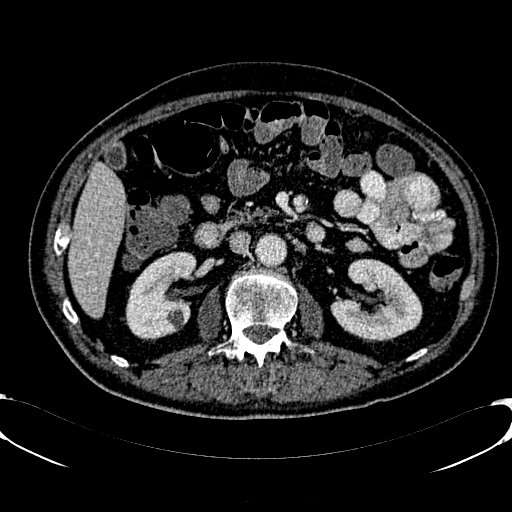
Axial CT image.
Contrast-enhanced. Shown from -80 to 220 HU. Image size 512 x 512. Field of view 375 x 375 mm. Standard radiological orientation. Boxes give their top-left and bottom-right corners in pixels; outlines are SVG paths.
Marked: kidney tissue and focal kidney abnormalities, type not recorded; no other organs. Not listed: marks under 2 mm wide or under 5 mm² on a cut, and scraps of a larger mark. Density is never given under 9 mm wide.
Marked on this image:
Right kidney tissue: outline M178 252H189L192 254L196 259L195 269L188 276H177L172 278L165 286L164 289L167 297L170 300L180 303L184 302L189 305L190 314L188 320L184 322L183 312L179 308H177L172 310L167 317V319L177 328L175 332L164 336H155L148 338L138 337L134 335L129 330L126 318V309L134 283L141 273L153 262L167 255Z; the slice crosses its mid portion. Left kidney tissue: outline M362 259L377 260L390 266L412 289L423 307L421 322L414 330L390 340L366 339L354 335L345 330L337 322L331 310L334 301L340 299H351L361 304L362 308L367 312L375 311L378 308V304L383 303L384 301L378 287L374 286L369 282L353 281L348 274V267L350 264L356 260Z, at the level of its mid portion.
16 x 12 mm lesion of the right kidney, posteromedial part, at x1=166 y1=307 x2=185 y2=330; mean about 15 HU, lower than the kidney tissue beside it (about 140 HU).
No focal abnormality is marked in the left kidney on this image.